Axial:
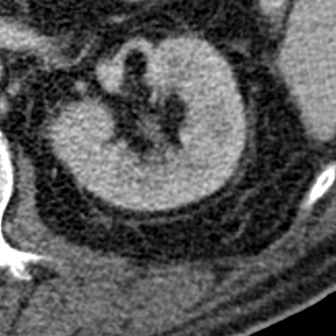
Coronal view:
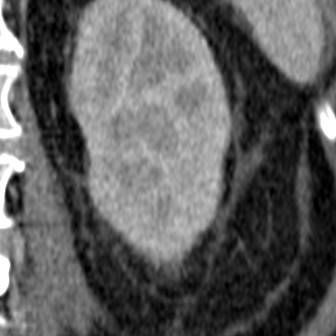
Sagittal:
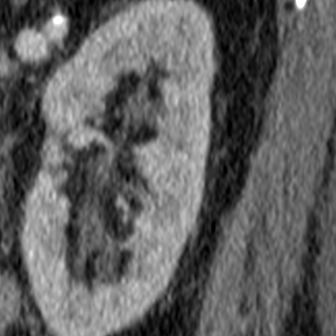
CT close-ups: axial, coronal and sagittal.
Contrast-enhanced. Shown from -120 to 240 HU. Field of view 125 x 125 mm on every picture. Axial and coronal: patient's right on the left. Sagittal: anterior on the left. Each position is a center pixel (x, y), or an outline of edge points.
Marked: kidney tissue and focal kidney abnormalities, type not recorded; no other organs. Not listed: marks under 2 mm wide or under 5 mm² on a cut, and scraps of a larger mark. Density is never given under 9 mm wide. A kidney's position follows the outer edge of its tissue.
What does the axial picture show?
Left kidney tissue: outline (169, 37) (201, 37) (205, 39) (207, 43) (211, 43) (216, 50) (224, 56) (226, 62) (230, 64) (230, 68) (234, 74) (234, 79) (238, 83) (239, 90) (241, 92) (243, 116) (247, 119) (247, 142) (243, 144) (241, 160) (235, 167) (232, 178) (225, 182) (222, 188) (214, 192) (211, 196) (199, 201) (194, 201) (192, 205) (186, 205) (176, 209) (163, 209) (161, 211) (136, 211) (134, 209) (115, 207) (108, 204) (107, 201) (98, 198) (94, 192) (90, 192) (81, 187) (75, 177) (75, 173) (71, 171) (65, 163) (63, 163) (56, 151) (56, 148) (52, 146) (50, 121) (58, 115) (62, 107) (74, 105) (76, 101) (101, 101) (102, 104) (112, 112) (112, 128) (108, 130) (109, 144) (120, 145) (125, 151) (139, 155) (143, 161) (165, 161) (171, 153) (178, 150) (179, 132) (181, 126) (185, 124) (185, 107) (181, 105) (181, 102) (175, 93) (167, 93) (165, 91) (159, 91) (150, 87) (143, 74) (147, 71) (147, 56) (152, 47) (159, 45) (163, 39) (167, 39).
No focal abnormality is recorded in the left kidney on this cut.
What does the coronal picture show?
Left kidney tissue: outline (95, 0) (164, 0) (175, 5) (179, 9) (183, 10) (202, 31) (208, 43) (208, 47) (212, 51) (214, 59) (224, 79) (224, 86) (230, 102) (232, 115) (232, 137) (224, 164) (224, 193) (222, 196) (221, 210) (219, 217) (215, 221) (212, 228) (202, 238) (184, 265) (179, 266) (174, 270) (170, 270) (165, 266) (154, 266) (148, 259) (142, 257) (140, 253) (126, 242) (123, 237) (118, 234) (98, 213) (89, 194) (89, 164) (85, 137) (81, 133) (77, 120) (72, 113) (69, 104) (68, 87) (71, 64) (75, 59) (79, 20) (82, 15) (82, 11).
No focal abnormality is recorded in the left kidney on this cut.
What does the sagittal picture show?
Left kidney tissue: outline (143, 0) (195, 1) (207, 11) (211, 21) (211, 31) (215, 38) (215, 76) (211, 80) (209, 95) (209, 104) (211, 107) (211, 129) (209, 133) (209, 153) (207, 156) (204, 197) (201, 202) (196, 226) (192, 230) (189, 240) (184, 245) (180, 253) (178, 264) (174, 269) (171, 282) (161, 298) (154, 303) (141, 319) (130, 324) (123, 331) (113, 332) (109, 335) (55, 335) (51, 329) (47, 326) (45, 317) (39, 309) (35, 298) (33, 285) (27, 271) (24, 252) (20, 245) (25, 222) (27, 196) (33, 186) (37, 173) (43, 164) (43, 149) (48, 131) (44, 116) (44, 93) (46, 85) (57, 70) (78, 52) (82, 44) (87, 41) (100, 26) (104, 25) (120, 10) (131, 6) (135, 2).
No focal abnormality is recorded in the left kidney on this cut.